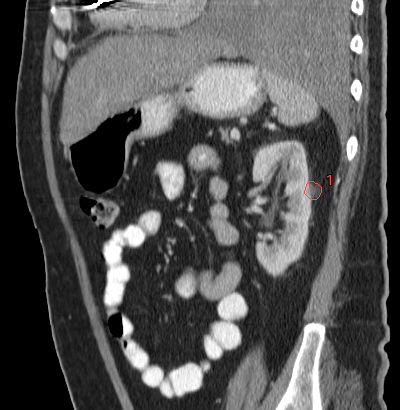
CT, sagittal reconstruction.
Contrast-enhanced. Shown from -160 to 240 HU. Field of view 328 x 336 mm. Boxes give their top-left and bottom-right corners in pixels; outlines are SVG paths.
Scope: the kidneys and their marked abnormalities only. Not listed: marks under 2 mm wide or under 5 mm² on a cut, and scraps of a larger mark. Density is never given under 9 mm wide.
Left kidney tissue: outline M284 141H297L302 144L306 151L309 176V184L306 192L313 200L311 205L312 213L309 219L308 235L301 257L297 261L292 263L282 275L271 276L259 263L256 254V246L259 241H263L270 246L271 245L279 239L280 233L285 227V214L289 209L287 206L289 199L286 197V184L289 178V167H284L279 163L274 168L273 172L267 179L262 183H255L253 181V165L259 150L266 146H270L274 143Z.
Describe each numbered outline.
1. 13 by 12 mm lesion of the left kidney, posterior part, about 15 HU inside, hypodense to the adjacent parenchyma (130 HU).